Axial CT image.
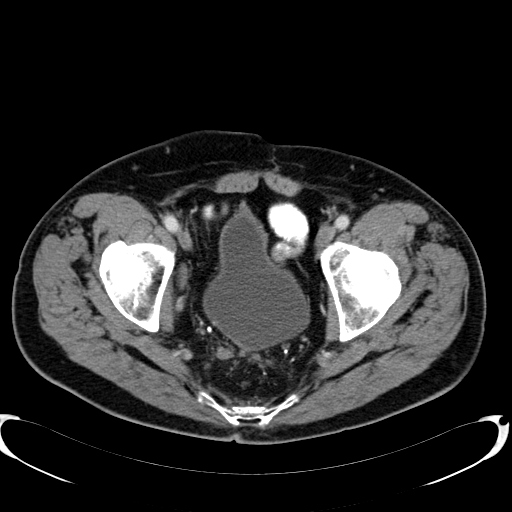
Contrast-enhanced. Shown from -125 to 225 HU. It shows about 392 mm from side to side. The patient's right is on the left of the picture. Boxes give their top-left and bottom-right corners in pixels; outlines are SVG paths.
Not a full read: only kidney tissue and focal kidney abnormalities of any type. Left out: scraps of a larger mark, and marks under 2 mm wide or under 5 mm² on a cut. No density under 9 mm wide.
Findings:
This slice is about 12 cm below the level of the kidneys and shows no kidney.